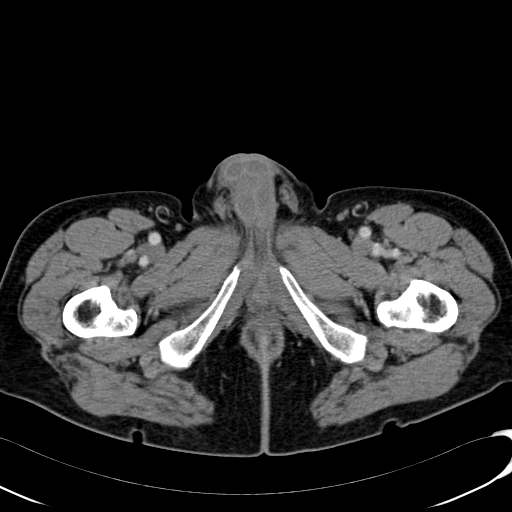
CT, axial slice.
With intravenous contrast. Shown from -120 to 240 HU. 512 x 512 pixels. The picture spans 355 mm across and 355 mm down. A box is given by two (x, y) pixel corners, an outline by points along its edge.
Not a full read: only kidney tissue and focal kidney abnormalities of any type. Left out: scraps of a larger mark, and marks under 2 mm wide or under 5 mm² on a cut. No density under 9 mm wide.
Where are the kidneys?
This slice is roughly 22 cm below the level of the kidneys and shows no kidney.
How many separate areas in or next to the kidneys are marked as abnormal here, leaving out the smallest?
None.